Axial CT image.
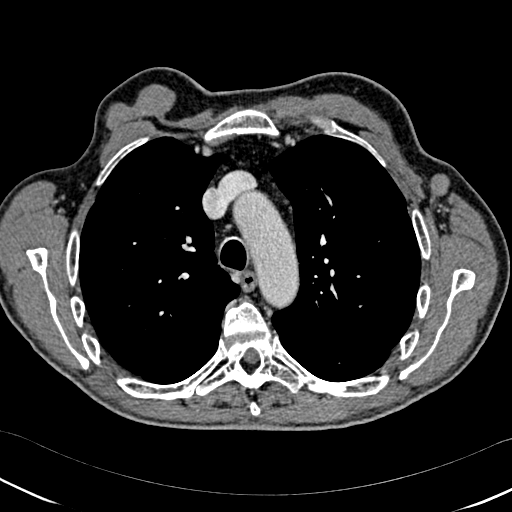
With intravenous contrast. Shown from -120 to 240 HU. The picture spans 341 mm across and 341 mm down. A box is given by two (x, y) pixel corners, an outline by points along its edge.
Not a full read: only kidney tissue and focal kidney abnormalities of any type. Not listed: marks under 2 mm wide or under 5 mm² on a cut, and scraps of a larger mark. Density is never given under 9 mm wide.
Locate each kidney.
No kidney is on this slice, which lies roughly 17 cm above the level of the kidneys.
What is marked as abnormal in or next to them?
None.